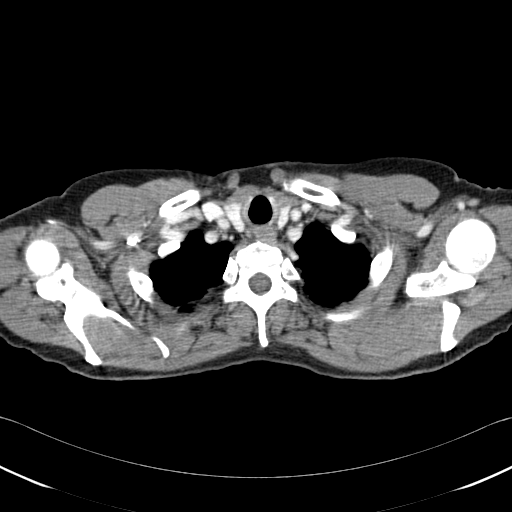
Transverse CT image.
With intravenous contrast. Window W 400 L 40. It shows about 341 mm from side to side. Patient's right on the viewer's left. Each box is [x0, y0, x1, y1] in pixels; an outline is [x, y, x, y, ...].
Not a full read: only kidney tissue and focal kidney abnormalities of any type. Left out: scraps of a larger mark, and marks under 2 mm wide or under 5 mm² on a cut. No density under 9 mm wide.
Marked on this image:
This slice is roughly 22 cm above the level of the kidneys and shows no kidney.